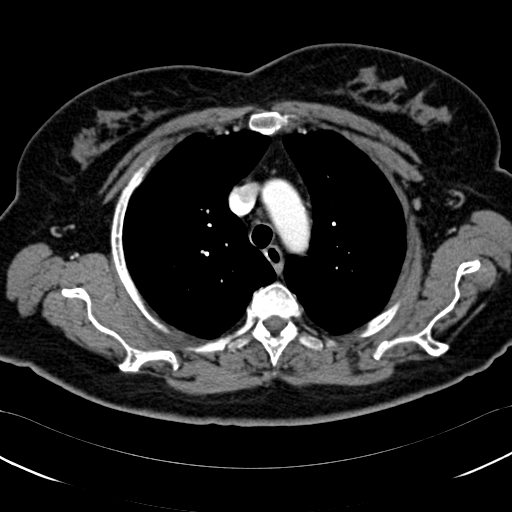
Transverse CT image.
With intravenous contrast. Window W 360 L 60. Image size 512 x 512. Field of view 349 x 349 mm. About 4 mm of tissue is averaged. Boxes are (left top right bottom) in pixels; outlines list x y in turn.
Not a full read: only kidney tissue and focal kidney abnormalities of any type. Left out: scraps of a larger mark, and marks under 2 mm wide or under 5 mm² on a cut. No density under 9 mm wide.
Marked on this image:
The slice lies above the level of the kidneys, by about 16 cm; no kidney tissue is cut.